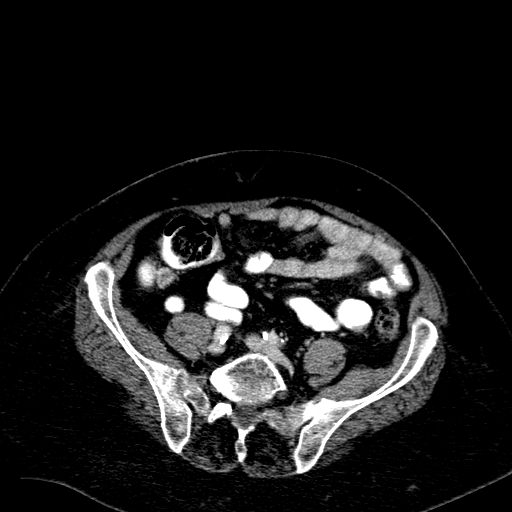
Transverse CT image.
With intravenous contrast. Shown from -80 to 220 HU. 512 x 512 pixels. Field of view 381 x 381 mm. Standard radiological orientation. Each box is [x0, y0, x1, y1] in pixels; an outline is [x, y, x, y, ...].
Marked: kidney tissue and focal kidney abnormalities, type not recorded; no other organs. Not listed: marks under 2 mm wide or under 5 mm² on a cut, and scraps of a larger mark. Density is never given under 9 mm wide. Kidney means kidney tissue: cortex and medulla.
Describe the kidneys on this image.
This slice is about 6 cm below the level of the kidneys and shows no kidney.